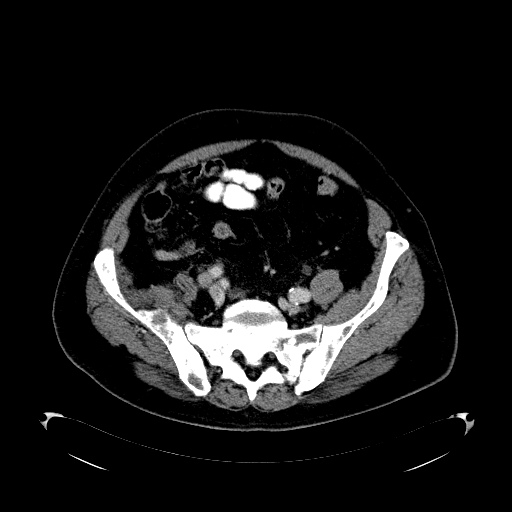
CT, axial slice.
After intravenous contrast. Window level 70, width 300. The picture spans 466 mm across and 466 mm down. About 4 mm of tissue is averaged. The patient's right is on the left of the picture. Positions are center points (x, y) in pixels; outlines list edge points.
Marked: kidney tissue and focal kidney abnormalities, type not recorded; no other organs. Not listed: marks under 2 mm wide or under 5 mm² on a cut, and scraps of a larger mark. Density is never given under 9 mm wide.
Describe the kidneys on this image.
This slice is about 11 cm below the level of the kidneys and shows no kidney.